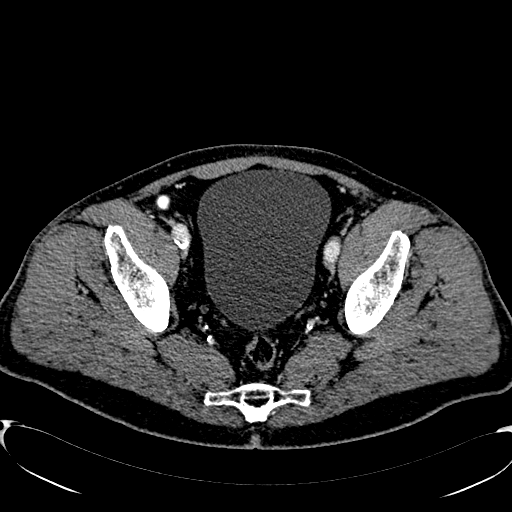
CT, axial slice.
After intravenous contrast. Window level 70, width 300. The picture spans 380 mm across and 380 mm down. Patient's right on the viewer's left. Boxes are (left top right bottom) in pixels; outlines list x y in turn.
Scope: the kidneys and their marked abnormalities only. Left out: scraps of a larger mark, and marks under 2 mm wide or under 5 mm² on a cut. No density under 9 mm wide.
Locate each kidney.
No kidney is on this slice, which lies roughly 14 cm below the level of the kidney.
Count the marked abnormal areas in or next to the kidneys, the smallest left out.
None.